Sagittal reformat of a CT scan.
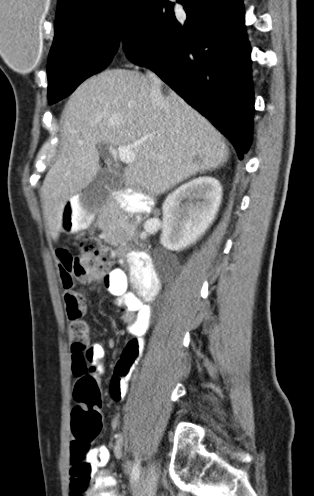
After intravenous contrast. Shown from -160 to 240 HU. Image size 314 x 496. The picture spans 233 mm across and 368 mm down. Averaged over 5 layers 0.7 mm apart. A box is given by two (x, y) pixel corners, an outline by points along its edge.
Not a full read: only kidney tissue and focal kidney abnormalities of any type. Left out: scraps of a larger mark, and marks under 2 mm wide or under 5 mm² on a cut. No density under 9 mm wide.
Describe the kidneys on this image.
Right kidney tissue: outline (207, 175) (216, 178) (222, 187) (222, 199) (213, 221) (206, 231) (195, 242) (186, 248) (178, 251) (168, 250) (164, 246) (161, 237) (163, 228) (163, 204) (165, 199) (179, 186) (194, 178).
No focal abnormality is marked in the right kidney on this image.